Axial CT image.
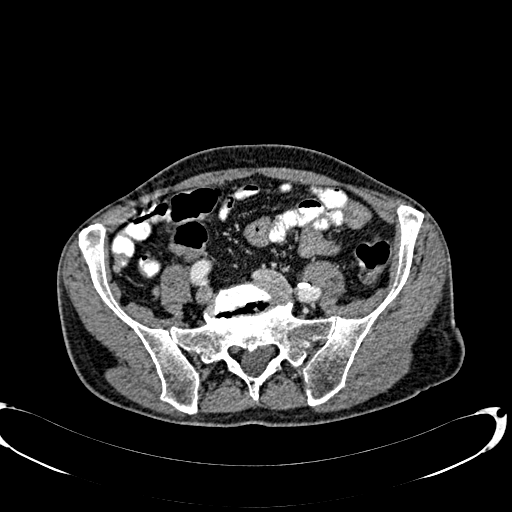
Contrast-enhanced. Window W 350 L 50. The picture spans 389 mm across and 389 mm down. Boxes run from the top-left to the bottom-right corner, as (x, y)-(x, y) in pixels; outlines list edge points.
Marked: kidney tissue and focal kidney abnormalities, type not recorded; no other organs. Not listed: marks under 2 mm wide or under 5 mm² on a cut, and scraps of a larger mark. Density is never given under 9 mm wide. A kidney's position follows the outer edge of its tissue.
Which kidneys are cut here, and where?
The slice lies below the level of the kidney, by about 7 cm; no kidney tissue is cut.
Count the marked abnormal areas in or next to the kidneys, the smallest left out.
None.